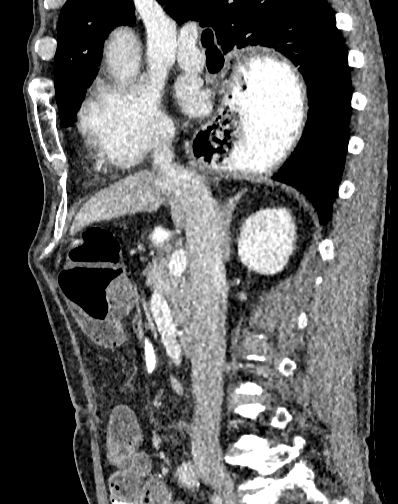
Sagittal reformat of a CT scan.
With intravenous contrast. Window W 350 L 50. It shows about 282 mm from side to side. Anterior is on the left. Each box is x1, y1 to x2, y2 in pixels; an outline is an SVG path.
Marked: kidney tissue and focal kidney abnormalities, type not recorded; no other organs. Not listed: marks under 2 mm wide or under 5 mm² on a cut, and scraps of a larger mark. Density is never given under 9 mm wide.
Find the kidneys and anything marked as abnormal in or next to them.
Right kidney tissue: outline M265 209L288 210L292 216L293 223L295 225V238L293 240L292 252L289 255L285 266L276 273L249 270L242 261L240 256L239 239L242 227L250 216Z.
No focal abnormality is marked in the right kidney on this image.